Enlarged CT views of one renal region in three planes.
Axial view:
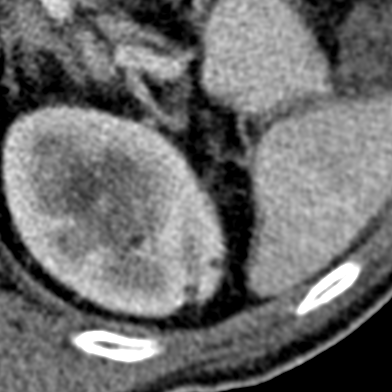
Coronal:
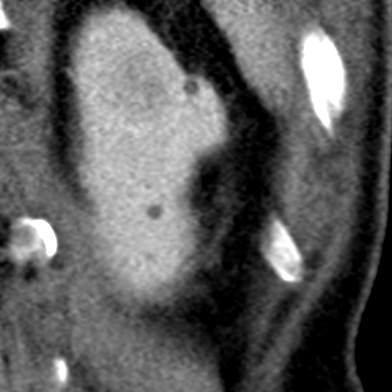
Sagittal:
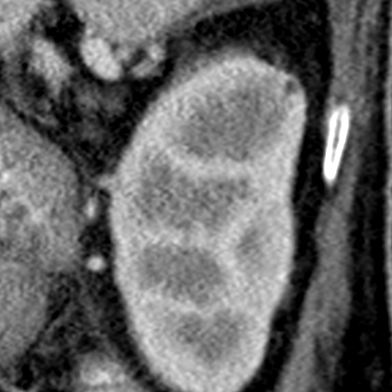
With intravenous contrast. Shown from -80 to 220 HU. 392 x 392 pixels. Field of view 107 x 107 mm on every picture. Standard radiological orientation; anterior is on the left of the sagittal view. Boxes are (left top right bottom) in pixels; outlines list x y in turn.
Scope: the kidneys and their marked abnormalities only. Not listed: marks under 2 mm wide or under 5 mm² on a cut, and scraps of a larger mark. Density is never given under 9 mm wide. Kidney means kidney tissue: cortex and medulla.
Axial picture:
The left renal parenchyma is at (1 99 226 319), at the level of its upper pole.
- Left renal focal lesion, at (67 152 112 212); seen only at its margin on this cut.
- Focal lesion of the left kidney, posterolateral part, 5 x 5 mm, at (180 281 201 304).
- Focal lesion of the left kidney, at (208 257 224 270); smaller than 5 mm in this plane.
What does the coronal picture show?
The left renal parenchyma is at (68 0 233 299).
Focal lesion of the left kidney, at (144 206 164 220); smaller than 5 mm in this plane.
Left renal focal lesion, at (180 78 202 98); smaller than 5 mm in this plane.
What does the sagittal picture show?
Left kidney tissue: (105 46 311 391).
Focal lesion of the left kidney, posterior upper pole, 6 x 4 mm, at (280 78 306 99).
The focal lesion at (180 281 201 304) (axial), (180 78 202 98) (coronal) and (280 78 306 99) (sagittal) is one and the same: left kidney, posterolateral upper pole, transverse 5 mm, AP 6 mm, craniocaudal 5 mm.